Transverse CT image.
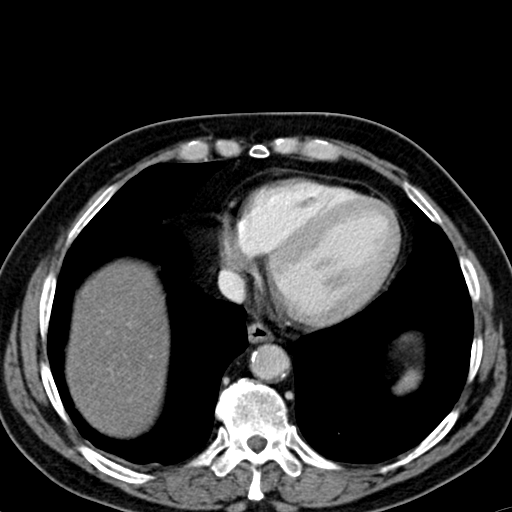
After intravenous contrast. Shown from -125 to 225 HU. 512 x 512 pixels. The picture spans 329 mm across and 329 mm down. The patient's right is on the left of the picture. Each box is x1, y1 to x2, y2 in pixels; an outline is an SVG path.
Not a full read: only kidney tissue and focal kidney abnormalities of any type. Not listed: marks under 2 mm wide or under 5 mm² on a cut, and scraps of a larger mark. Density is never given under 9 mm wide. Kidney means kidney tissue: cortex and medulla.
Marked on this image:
No kidney is on this slice, which lies roughly 5 cm above the level of the kidneys.